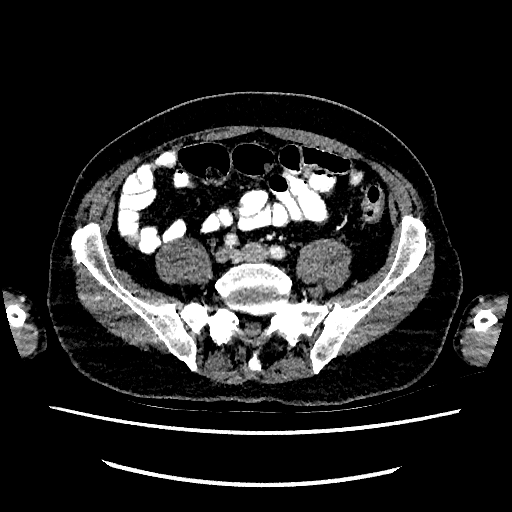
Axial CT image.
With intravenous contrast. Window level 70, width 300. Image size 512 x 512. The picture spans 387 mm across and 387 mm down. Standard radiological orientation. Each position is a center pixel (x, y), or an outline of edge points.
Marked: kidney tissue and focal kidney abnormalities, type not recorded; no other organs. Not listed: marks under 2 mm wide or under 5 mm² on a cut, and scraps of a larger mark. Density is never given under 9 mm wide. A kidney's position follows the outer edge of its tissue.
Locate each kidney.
This slice is roughly 7 cm below the level of the kidney and shows no kidney.
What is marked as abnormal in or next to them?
None.